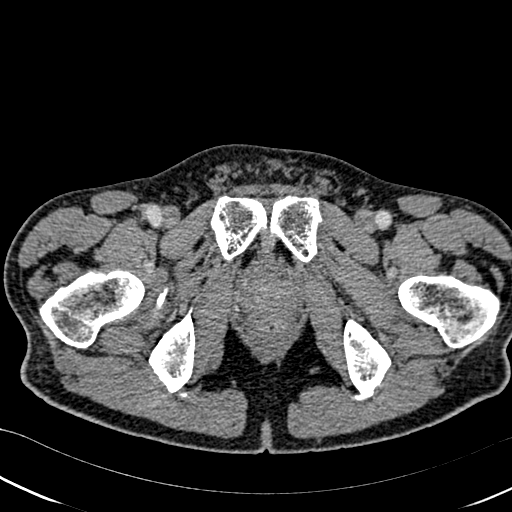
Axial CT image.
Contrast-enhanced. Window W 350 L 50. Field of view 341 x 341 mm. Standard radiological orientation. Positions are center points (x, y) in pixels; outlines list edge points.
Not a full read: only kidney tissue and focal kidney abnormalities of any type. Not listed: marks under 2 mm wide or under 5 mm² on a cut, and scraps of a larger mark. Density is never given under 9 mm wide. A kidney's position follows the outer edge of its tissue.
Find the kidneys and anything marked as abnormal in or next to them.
The slice lies below the level of the kidneys, by roughly 21 cm; no kidney tissue is cut.